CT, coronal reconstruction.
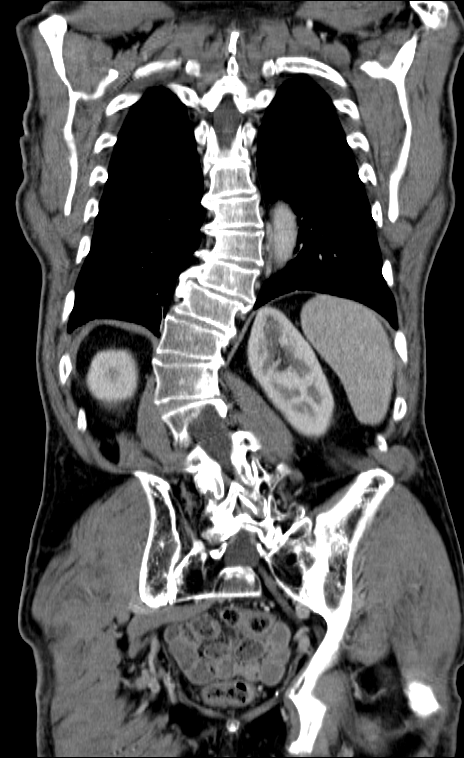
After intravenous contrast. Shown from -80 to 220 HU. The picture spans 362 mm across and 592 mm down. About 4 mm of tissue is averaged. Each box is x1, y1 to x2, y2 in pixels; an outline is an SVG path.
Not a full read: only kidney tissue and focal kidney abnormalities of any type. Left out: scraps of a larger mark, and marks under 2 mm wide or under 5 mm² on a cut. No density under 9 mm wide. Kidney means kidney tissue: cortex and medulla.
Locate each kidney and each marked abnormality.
Right kidney tissue: x1=86 y1=349 x2=139 y2=406. The left renal parenchyma is at x1=246 y1=305 x2=336 y2=439.
No focal lesion is recorded in either kidney on this cut.